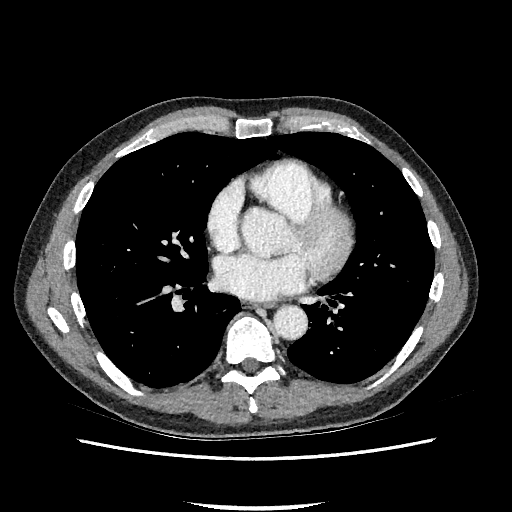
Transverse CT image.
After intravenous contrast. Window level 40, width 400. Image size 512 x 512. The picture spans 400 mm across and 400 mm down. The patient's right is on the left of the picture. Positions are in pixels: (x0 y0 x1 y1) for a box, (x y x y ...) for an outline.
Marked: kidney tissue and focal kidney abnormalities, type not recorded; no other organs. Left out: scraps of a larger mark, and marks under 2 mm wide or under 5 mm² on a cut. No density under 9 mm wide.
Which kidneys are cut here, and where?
No kidney is on this slice, which lies roughly 11 cm above the level of the kidneys.
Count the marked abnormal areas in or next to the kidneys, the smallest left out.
None.